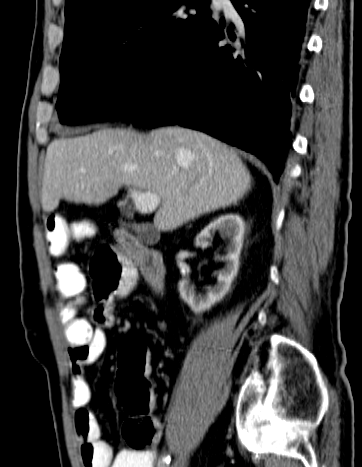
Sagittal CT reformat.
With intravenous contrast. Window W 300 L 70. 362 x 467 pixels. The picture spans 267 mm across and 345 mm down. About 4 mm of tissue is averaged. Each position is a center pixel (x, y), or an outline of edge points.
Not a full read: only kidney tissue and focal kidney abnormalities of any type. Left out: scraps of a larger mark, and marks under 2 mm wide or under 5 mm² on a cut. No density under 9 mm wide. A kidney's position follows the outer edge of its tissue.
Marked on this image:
Right kidney tissue: outline (223, 213) (237, 213) (241, 217) (245, 225) (244, 240) (239, 265) (234, 280) (224, 297) (207, 311) (202, 313) (195, 313) (183, 300) (179, 289) (179, 284) (183, 279) (187, 280) (193, 286) (197, 293) (202, 296) (205, 294) (219, 279) (218, 277) (225, 264) (225, 257) (228, 249) (227, 246) (223, 245) (226, 243) (227, 241) (220, 234) (215, 232) (206, 243) (207, 246) (197, 246) (195, 242) (198, 239) (198, 234) (205, 226).
No focal abnormality is marked in the right kidney on this image.